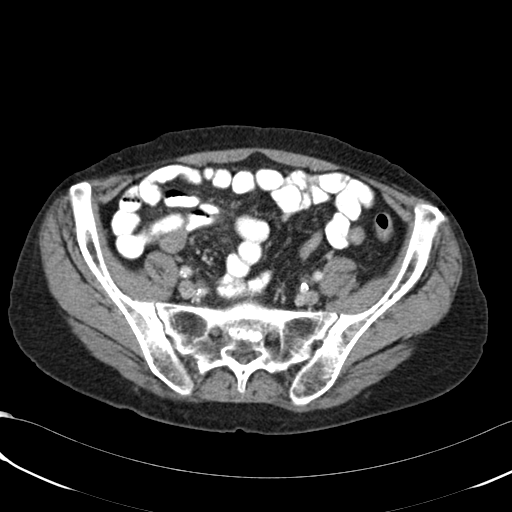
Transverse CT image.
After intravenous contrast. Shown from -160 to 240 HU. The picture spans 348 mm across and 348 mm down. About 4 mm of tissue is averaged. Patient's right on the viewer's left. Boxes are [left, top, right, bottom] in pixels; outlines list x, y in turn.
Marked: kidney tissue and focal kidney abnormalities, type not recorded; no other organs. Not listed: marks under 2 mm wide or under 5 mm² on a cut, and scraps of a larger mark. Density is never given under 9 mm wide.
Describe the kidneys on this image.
This slice is roughly 7 cm below the level of the kidneys and shows no kidney.